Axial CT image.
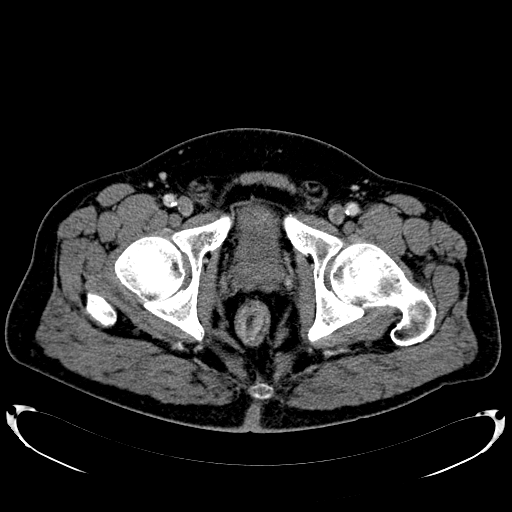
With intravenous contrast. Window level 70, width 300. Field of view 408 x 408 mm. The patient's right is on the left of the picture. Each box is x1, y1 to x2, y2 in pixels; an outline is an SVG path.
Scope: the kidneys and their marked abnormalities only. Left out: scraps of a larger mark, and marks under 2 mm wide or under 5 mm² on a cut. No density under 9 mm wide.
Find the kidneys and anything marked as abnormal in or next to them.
The slice lies below the level of the kidneys, by roughly 15 cm; no kidney tissue is cut.